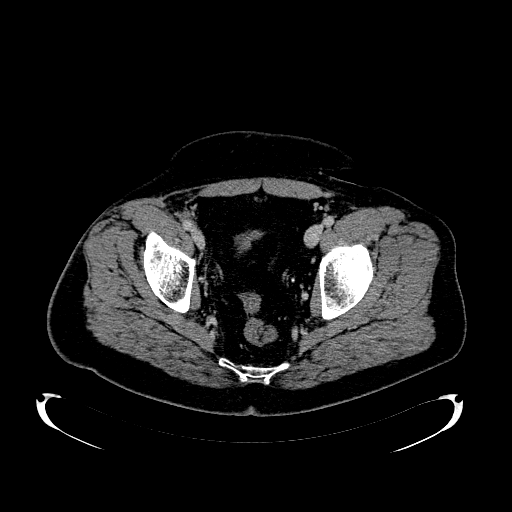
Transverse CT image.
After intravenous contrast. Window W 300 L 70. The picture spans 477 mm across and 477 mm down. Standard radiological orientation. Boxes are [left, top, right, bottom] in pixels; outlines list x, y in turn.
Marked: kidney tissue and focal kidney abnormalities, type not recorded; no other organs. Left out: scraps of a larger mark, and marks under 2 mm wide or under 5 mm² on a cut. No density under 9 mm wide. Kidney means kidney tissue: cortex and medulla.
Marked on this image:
This slice is roughly 17 cm below the level of the kidneys and shows no kidney.